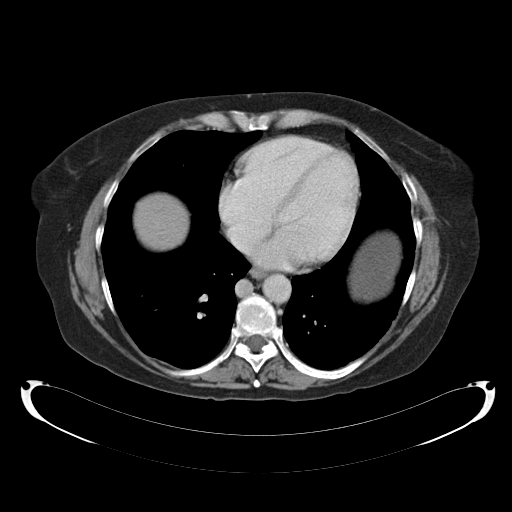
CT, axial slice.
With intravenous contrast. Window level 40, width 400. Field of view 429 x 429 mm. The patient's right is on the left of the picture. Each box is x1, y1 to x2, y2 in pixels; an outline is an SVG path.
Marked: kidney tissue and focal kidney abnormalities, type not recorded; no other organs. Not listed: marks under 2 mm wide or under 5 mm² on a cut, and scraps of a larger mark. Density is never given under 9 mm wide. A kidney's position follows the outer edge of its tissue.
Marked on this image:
This slice is roughly 8 cm above the level of the kidney and shows no kidney.